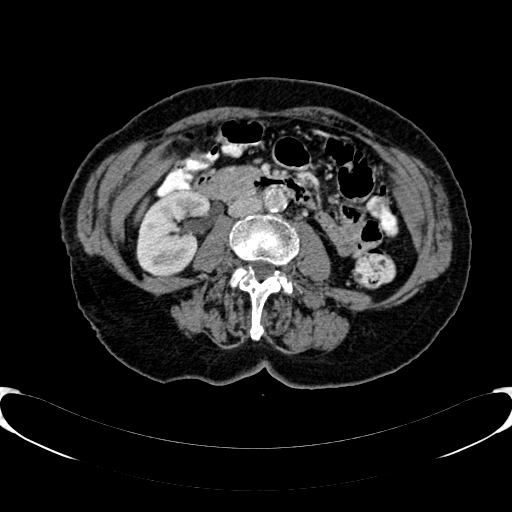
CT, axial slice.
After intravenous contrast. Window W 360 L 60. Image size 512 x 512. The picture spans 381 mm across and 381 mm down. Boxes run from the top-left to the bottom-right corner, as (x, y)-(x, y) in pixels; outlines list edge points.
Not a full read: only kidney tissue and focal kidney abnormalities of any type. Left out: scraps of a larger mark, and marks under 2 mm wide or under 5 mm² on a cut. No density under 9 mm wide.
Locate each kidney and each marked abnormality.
The right renal parenchyma is at (135, 189)-(212, 277), at the level of its interpolar region. The left kidney is not seen on this cut.
The right kidney shows no marked focal abnormality here.